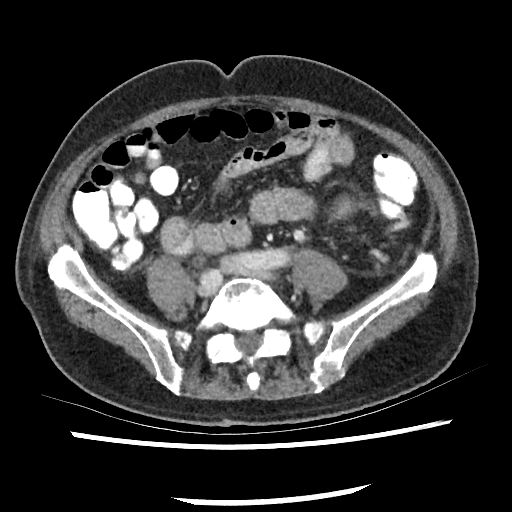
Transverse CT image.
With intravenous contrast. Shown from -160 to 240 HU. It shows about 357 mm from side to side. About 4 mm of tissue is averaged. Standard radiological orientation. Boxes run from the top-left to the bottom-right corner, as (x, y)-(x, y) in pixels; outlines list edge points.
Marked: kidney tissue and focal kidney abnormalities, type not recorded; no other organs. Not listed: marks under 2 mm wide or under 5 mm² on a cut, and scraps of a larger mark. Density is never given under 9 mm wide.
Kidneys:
The right kidney is not seen on this cut. No left kidney tissue is outlined on this cut, only the abnormality.
[{"finding": "abnormality", "kidney": "left", "size": "1.7 x 1.4 cm", "location": "(331, 196)-(356, 220)"}]